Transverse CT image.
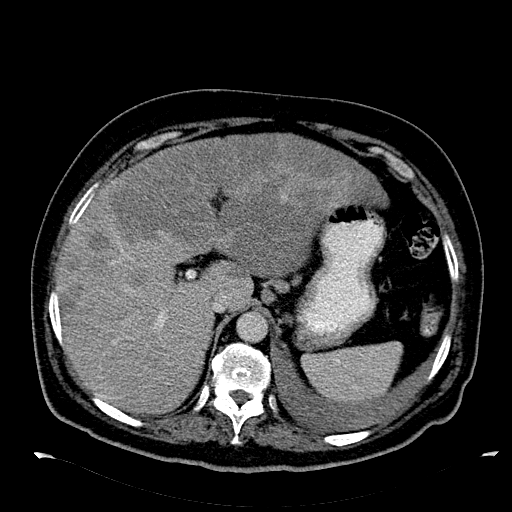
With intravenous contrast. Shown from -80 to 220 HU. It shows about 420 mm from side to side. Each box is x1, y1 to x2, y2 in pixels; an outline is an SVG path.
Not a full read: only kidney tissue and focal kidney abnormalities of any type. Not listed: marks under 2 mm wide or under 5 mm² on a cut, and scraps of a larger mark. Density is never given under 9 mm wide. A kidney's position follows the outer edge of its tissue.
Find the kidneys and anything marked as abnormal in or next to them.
No kidney is on this slice, which lies about 3 cm above the level of the kidneys.